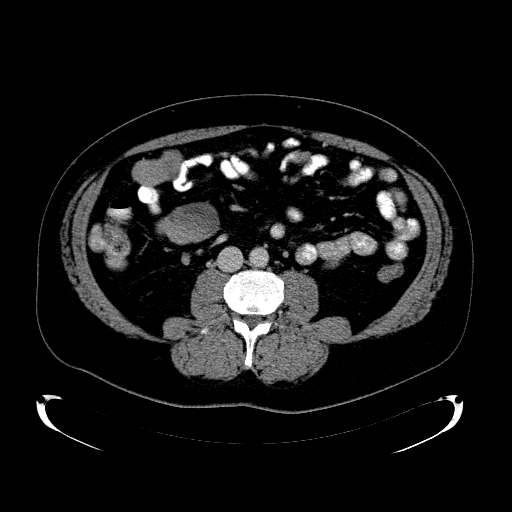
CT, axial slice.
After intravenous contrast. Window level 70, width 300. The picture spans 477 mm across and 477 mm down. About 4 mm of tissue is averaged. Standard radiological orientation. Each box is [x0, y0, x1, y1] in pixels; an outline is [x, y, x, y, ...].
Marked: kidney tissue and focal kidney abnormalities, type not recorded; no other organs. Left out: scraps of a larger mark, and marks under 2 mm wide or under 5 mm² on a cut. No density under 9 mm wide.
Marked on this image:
The slice lies below the level of the kidneys, by less than 3 cm; no kidney tissue is cut.